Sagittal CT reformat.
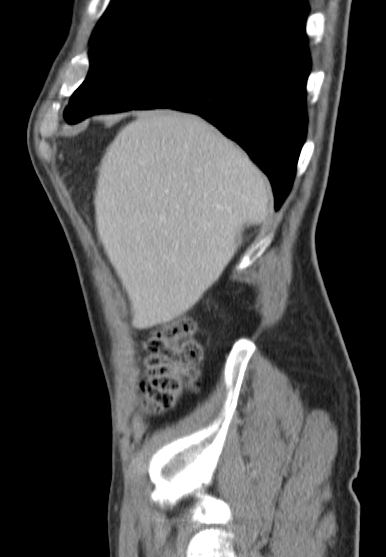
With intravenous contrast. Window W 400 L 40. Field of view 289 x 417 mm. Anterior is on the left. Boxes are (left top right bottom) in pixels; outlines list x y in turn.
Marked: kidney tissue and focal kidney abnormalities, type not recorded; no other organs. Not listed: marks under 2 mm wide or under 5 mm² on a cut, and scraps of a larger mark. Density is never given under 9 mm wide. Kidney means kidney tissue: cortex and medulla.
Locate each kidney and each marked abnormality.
No right kidney tissue is outlined on this cut, only the focal abnormality.
Focal abnormality of the right kidney, at (236 231 241 237); only its edge is cut here.